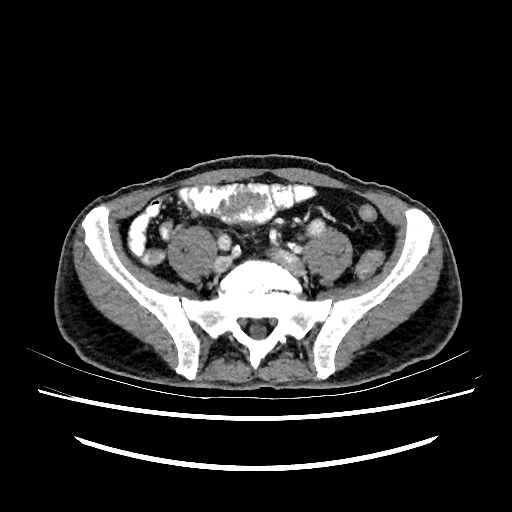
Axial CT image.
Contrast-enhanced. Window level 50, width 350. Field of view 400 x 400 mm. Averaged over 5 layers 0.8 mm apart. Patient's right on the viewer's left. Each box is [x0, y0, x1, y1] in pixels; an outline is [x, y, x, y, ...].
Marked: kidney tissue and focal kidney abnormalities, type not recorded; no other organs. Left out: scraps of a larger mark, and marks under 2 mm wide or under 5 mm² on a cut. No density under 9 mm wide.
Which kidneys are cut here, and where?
No kidney is on this slice, which lies roughly 7 cm below the level of the kidneys.
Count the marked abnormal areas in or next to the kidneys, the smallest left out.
None.